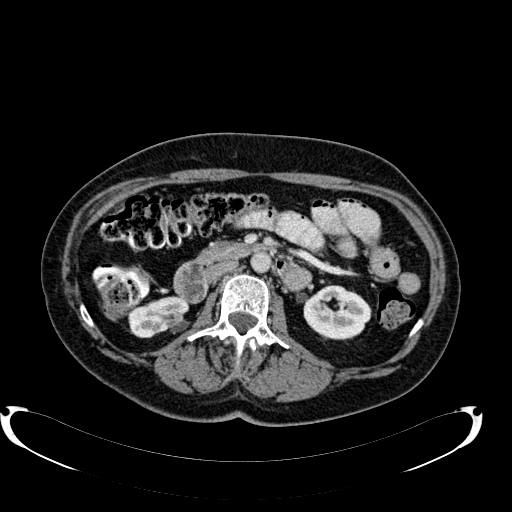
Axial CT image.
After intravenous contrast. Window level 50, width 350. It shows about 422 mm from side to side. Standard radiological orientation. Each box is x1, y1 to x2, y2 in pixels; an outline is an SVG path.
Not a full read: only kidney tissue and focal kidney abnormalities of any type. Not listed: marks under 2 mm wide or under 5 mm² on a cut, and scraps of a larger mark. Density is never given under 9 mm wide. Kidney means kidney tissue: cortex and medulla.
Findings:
Right kidney tissue: outline M166 297L184 298L188 303L187 312L172 314L169 317H167L165 319L166 330L155 332L152 336L140 337L133 334L130 325L131 313L138 307L145 306L150 302L157 301L161 298Z, cut through its lower pole. Left kidney tissue: outline M330 285H339L349 291L354 292L355 294L362 297L370 307L371 315L369 322L365 325L363 331L360 334L352 337L351 339H330L329 337L320 335L318 332L311 328V326L307 323L304 316V308L309 298L316 295L326 286Z.
No focal abnormality is marked in either kidney on this image.